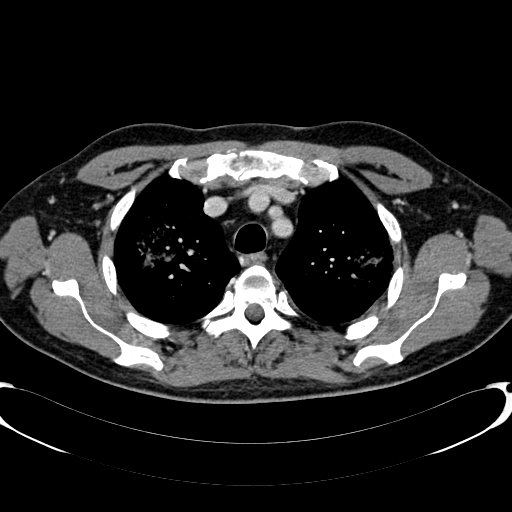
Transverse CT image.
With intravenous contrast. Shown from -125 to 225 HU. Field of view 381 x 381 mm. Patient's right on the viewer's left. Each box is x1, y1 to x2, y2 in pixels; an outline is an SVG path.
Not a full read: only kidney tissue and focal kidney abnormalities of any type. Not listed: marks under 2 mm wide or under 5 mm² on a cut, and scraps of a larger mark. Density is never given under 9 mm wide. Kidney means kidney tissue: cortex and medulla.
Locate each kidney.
No kidney is on this slice, which lies roughly 19 cm above the level of the kidneys.
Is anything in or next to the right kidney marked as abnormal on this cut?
No.
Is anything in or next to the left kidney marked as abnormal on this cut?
No.